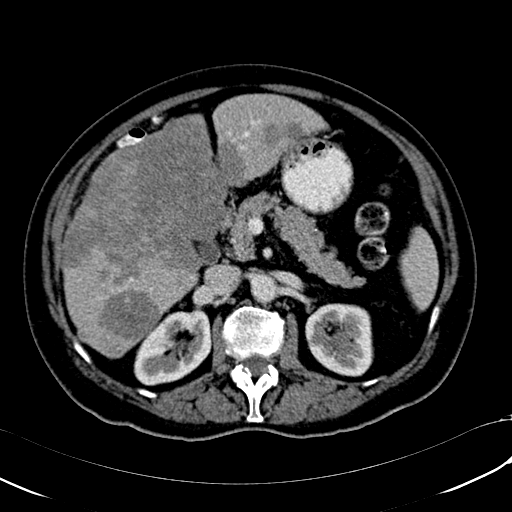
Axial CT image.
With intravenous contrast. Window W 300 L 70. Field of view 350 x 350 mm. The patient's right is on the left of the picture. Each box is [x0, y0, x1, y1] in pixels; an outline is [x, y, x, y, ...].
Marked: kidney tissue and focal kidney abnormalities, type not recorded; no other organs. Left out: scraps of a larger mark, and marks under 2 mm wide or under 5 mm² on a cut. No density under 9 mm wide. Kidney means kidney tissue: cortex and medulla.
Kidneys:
Right kidney [132, 310, 213, 388]. Left kidney [304, 302, 375, 378].
No focal abnormality is recorded in either kidney on this cut.